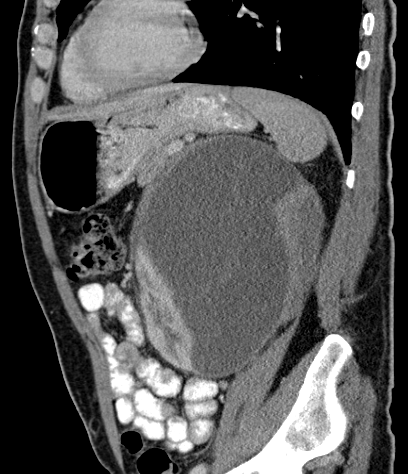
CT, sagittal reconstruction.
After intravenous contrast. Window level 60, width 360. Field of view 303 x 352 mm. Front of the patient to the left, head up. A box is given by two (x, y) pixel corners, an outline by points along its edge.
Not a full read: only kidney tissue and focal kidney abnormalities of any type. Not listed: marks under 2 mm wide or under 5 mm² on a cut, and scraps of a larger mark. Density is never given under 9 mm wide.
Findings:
Left kidney tissue: in two parts, outline (134, 240) (139, 251) (151, 262) (155, 272) (165, 283) (165, 291) (176, 309) (182, 324) (186, 327) (186, 330) (189, 332) (188, 336) (191, 344) (189, 358) (190, 365) (192, 368) (191, 372) (183, 370) (165, 360) (150, 341) (141, 297) (139, 279) (131, 257) (131, 244) and outline (295, 174) (300, 175) (320, 196) (319, 211) (322, 224) (322, 240) (320, 255) (308, 277) (301, 300) (292, 319) (287, 322) (282, 320) (282, 315) (285, 311) (285, 303) (293, 293) (286, 285) (292, 267) (292, 259) (289, 250) (281, 238) (278, 227) (277, 206) (296, 189) (294, 183).
18.1 x 12.5 cm focal lesion of the left kidney, outline (228, 135) (245, 136) (256, 141) (264, 142) (273, 146) (272, 151) (278, 157) (285, 161) (295, 172) (294, 182) (296, 190) (277, 207) (277, 217) (280, 233) (283, 241) (289, 249) (293, 262) (291, 273) (286, 282) (286, 284) (293, 291) (293, 294) (286, 302) (285, 312) (282, 316) (282, 318) (287, 323) (279, 329) (280, 332) (265, 345) (253, 360) (242, 368) (228, 375) (222, 377) (204, 377) (192, 371) (191, 369) (189, 360) (191, 346) (189, 338) (187, 335) (189, 333) (186, 331) (186, 328) (181, 324) (180, 318) (165, 292) (165, 284) (155, 273) (151, 263) (138, 251) (134, 241) (134, 223) (138, 204) (148, 189) (161, 176) (165, 162) (171, 154) (187, 147) (195, 141) (210, 137); mean about 20 HU, darker than the nearby kidney tissue (about 65 HU).